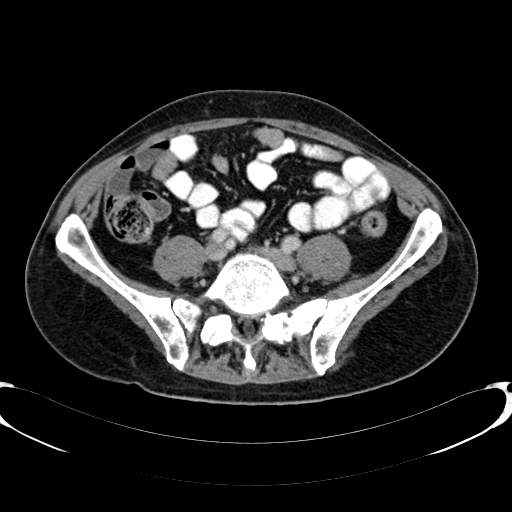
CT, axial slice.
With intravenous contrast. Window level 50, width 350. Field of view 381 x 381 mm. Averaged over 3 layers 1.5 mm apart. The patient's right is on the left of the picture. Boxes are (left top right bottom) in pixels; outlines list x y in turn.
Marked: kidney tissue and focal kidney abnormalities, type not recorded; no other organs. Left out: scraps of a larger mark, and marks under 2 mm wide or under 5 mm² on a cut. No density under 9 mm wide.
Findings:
No kidney is on this slice, which lies roughly 7 cm below the level of the kidneys.